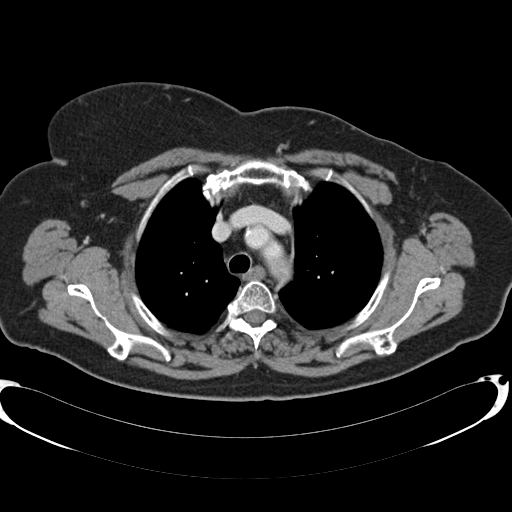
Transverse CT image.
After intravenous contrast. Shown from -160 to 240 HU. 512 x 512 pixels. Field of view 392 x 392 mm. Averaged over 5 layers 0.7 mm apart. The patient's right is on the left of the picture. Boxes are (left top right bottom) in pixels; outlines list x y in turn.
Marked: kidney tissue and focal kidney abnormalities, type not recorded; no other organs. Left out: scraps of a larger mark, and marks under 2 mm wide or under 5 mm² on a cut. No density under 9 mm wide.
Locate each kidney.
This slice is about 18 cm above the level of the kidneys and shows no kidney.
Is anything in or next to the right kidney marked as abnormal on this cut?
No.
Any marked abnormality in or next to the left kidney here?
No.